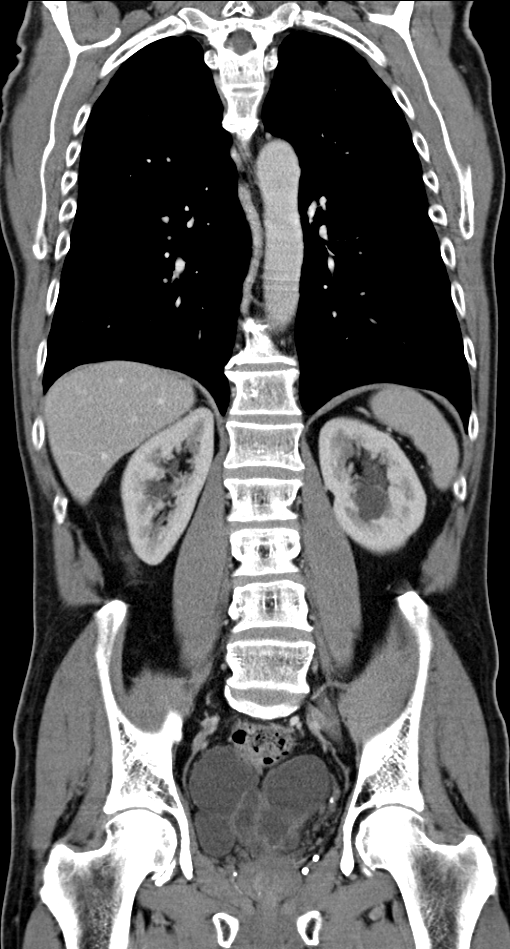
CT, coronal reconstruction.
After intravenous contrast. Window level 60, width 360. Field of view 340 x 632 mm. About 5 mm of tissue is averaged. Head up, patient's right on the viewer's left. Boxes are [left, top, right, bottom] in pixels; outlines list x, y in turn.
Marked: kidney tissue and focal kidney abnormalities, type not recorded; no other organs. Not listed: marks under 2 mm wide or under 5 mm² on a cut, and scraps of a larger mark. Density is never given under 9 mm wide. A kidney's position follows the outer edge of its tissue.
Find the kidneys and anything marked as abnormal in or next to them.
The right renal parenchyma is at [120, 407, 216, 567]. The left renal parenchyma is at [317, 416, 429, 554].
Left renal lesion, at point (371, 511); drawn on only a few slices.
No lesion is recorded in the right kidney on this cut.